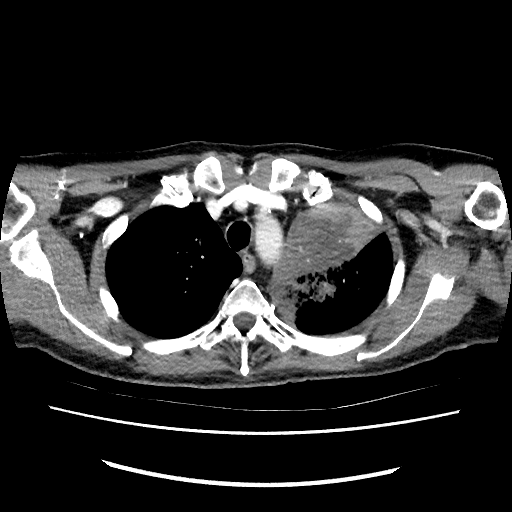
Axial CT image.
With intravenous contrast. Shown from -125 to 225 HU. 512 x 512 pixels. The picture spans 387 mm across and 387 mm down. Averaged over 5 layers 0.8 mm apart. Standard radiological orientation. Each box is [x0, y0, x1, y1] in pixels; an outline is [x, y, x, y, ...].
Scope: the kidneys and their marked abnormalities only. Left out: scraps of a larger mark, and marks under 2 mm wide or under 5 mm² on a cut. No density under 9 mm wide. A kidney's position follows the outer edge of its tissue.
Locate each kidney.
This slice is roughly 23 cm above the level of the kidney and shows no kidney.
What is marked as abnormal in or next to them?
None.